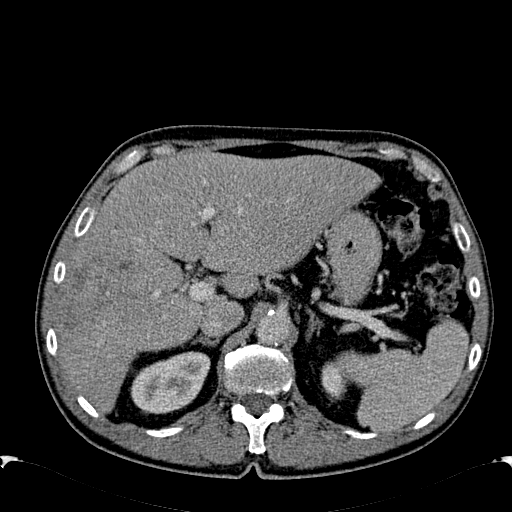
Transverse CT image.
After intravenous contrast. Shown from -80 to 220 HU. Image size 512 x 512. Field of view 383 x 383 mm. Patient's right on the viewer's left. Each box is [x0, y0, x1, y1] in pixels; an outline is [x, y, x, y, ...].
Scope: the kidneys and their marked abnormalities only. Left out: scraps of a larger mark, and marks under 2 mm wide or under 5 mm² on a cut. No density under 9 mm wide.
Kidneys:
Right kidney [130, 350, 213, 415]; the slice crosses its upper pole. The left renal parenchyma is at [320, 361, 347, 400]; the slice crosses its upper pole.
No focal abnormality is marked in either kidney on this image.